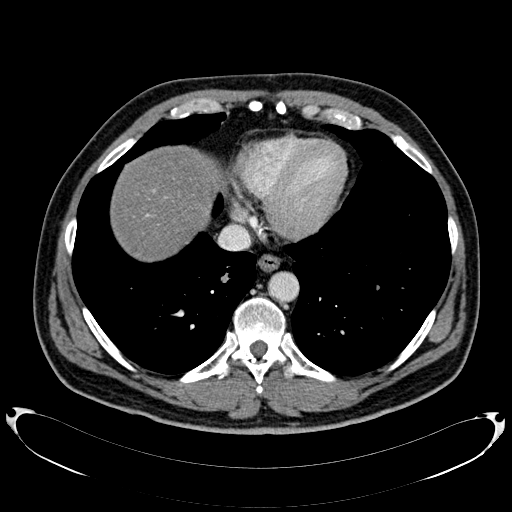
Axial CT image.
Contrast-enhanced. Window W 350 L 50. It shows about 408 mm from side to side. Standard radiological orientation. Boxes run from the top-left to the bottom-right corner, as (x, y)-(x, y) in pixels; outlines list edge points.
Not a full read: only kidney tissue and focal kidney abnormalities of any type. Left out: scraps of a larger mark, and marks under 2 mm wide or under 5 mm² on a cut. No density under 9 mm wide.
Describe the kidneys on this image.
The slice lies above the level of the kidneys, by about 10 cm; no kidney tissue is cut.